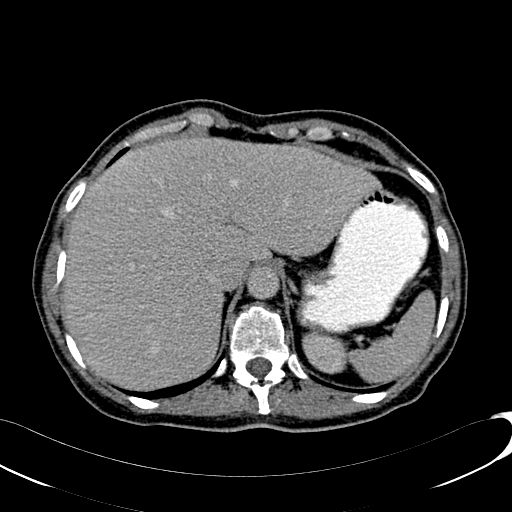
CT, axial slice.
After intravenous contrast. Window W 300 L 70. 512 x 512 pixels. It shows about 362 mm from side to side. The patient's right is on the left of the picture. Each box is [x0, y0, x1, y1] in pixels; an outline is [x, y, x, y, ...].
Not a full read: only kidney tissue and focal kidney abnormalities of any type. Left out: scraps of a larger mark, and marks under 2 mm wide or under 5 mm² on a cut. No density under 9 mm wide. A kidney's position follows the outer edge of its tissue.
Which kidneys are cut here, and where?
The right kidney is not seen on this cut. Left kidney tissue: outline [306, 337, 333, 338, 341, 342, 344, 347, 345, 354, 344, 369, 341, 372, 327, 373, 315, 368, 313, 364, 310, 362, 310, 360, 307, 358, 306, 352, 304, 351, 303, 339], at the level of its upper pole.
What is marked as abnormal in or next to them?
No focal abnormality is marked in the left kidney on this image.